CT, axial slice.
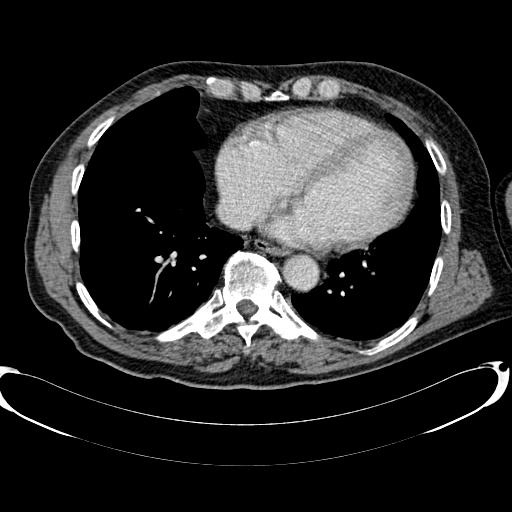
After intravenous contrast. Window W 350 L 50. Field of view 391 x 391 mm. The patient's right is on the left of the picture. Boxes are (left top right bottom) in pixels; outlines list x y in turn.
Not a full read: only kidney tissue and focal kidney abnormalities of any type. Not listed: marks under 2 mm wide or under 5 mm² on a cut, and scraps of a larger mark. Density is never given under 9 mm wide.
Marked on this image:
The slice lies above the level of the kidneys, by roughly 9 cm; no kidney tissue is cut.